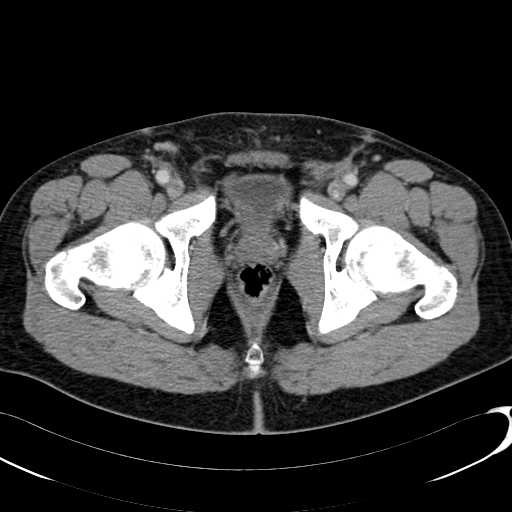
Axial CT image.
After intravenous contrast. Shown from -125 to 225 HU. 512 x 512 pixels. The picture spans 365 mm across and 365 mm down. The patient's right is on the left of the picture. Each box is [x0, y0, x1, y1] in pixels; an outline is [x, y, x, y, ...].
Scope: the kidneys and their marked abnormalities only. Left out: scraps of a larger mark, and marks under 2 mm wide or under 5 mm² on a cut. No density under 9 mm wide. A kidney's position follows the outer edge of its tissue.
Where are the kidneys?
The slice lies below the level of the kidneys, by roughly 21 cm; no kidney tissue is cut.
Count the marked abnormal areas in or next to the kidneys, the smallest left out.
None.